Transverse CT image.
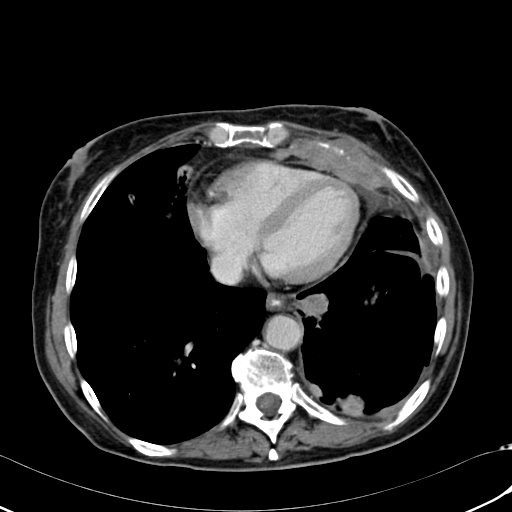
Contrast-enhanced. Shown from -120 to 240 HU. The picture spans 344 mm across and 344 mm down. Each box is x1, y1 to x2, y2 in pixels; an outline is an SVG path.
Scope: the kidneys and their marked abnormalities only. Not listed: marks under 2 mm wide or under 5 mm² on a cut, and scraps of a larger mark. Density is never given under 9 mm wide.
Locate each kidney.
No kidney is on this slice, which lies roughly 7 cm above the level of the kidneys.
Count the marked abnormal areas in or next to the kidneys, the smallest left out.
None.